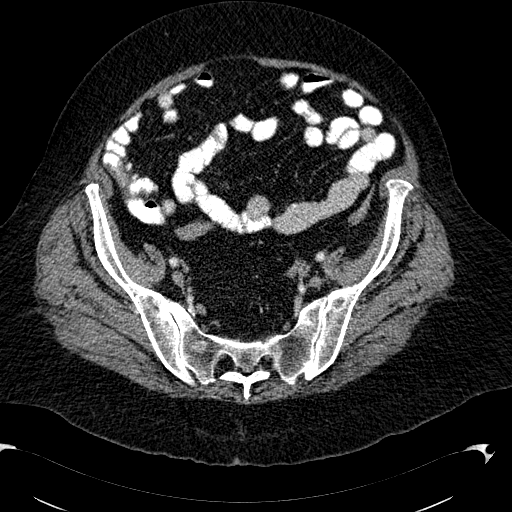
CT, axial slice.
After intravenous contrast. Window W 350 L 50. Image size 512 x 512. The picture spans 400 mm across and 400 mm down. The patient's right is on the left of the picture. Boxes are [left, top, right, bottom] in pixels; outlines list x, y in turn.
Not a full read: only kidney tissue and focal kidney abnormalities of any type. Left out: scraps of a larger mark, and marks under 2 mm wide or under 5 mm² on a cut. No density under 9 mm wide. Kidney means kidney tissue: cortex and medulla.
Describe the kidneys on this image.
This slice is roughly 9 cm below the level of the kidneys and shows no kidney.